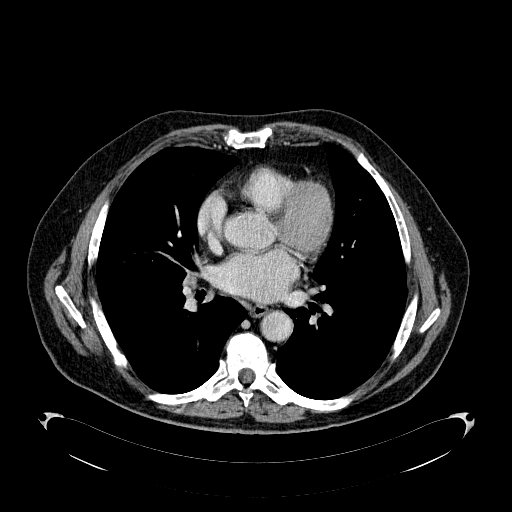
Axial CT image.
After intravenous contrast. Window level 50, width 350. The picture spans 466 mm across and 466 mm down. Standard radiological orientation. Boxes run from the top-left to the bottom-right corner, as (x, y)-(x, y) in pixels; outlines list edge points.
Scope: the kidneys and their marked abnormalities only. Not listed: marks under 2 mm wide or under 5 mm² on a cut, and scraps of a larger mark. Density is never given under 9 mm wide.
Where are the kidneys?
No kidney is on this slice, which lies roughly 16 cm above the level of the kidneys.
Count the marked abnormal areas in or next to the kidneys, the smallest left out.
None.